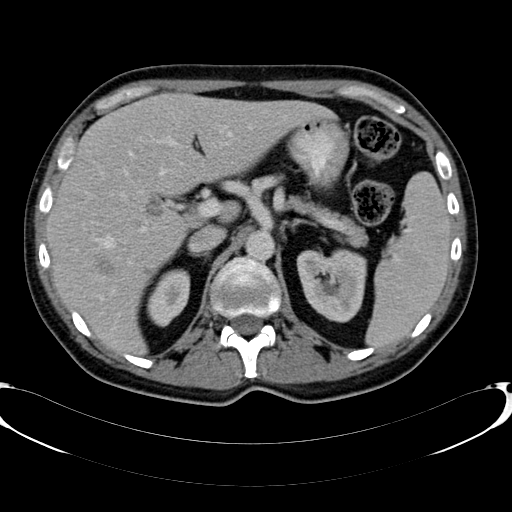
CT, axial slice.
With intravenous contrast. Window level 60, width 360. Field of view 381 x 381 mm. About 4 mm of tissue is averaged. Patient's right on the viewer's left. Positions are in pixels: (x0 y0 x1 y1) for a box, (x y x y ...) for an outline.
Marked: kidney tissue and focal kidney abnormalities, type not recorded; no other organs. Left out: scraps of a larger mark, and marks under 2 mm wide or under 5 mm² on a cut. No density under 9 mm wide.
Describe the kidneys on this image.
Right kidney (146 268 192 327), at the level of its upper pole. Left kidney (294 248 368 325).
No focal abnormality is marked in either kidney on this image.